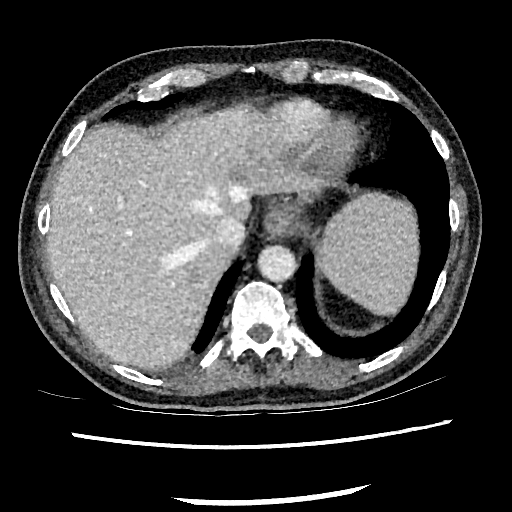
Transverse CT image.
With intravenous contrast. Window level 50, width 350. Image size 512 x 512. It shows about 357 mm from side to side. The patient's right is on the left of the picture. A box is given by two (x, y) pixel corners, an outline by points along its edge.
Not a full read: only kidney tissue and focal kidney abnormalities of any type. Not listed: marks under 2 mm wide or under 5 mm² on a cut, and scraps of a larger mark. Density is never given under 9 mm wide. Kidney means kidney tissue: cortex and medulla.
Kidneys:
The slice lies above the level of the kidneys, by about 3 cm; no kidney tissue is cut.